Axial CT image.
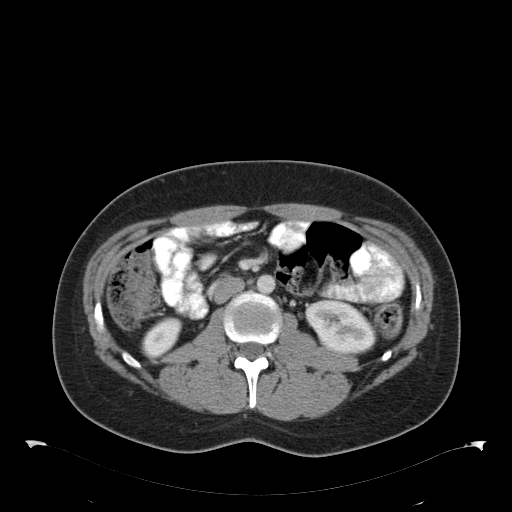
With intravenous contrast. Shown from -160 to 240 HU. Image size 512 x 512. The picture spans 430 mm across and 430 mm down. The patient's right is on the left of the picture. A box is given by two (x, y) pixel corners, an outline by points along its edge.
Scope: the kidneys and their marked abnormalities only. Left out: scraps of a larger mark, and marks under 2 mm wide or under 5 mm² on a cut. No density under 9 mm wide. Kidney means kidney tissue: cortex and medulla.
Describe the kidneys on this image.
Right kidney (141, 316)-(183, 362), at the level of its lower pole. Left kidney (303, 298)-(378, 357), at the level of its lower pole.
No focal abnormality is marked in either kidney on this image.